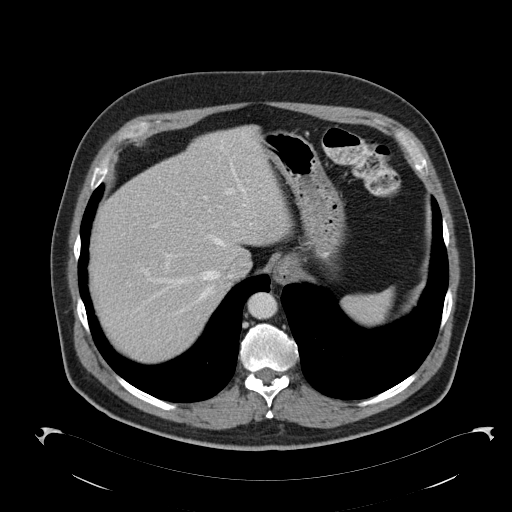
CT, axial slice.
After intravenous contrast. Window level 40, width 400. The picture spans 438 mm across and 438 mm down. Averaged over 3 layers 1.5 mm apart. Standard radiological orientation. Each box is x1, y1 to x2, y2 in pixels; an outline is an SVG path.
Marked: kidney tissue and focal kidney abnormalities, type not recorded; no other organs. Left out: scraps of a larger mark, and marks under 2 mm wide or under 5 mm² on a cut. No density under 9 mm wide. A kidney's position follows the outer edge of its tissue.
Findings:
The slice lies above the level of the kidneys, by roughly 5 cm; no kidney tissue is cut.